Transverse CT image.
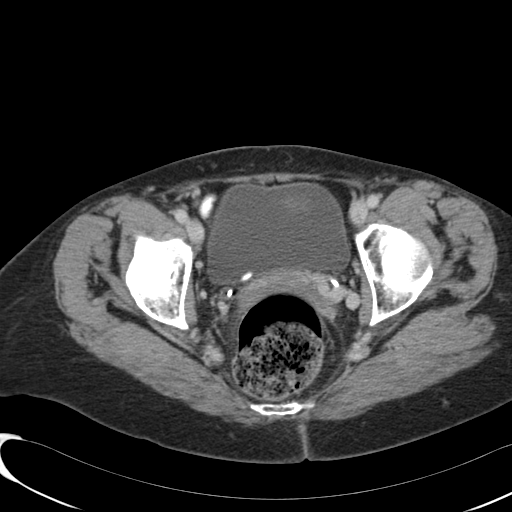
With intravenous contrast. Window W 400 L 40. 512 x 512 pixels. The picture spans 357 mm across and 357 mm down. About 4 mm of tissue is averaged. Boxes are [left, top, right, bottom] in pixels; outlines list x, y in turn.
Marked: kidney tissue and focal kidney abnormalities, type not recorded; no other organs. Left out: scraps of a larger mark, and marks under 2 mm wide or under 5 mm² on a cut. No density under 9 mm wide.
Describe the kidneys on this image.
The slice lies below the level of the kidneys, by roughly 15 cm; no kidney tissue is cut.